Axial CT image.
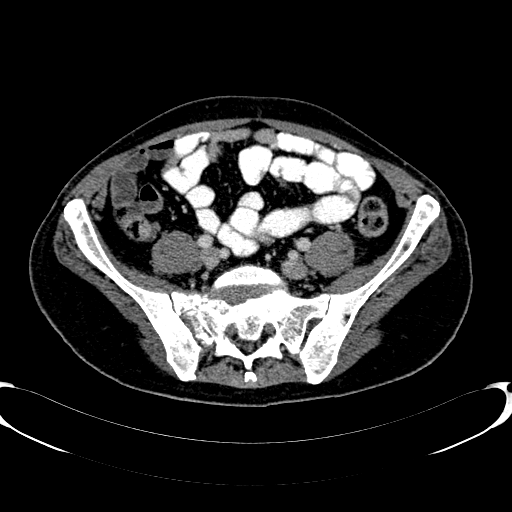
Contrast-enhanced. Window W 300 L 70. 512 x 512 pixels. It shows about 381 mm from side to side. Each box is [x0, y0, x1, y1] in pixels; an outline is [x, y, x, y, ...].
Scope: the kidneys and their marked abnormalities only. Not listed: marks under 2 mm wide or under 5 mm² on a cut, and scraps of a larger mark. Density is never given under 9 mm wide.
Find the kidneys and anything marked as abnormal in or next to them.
No kidney is on this slice, which lies roughly 9 cm below the level of the kidneys.